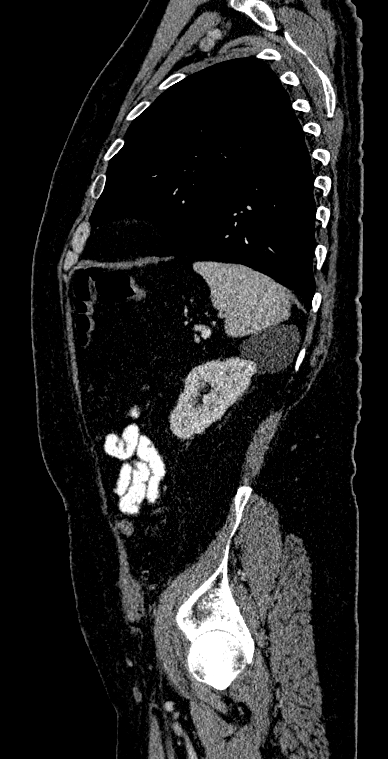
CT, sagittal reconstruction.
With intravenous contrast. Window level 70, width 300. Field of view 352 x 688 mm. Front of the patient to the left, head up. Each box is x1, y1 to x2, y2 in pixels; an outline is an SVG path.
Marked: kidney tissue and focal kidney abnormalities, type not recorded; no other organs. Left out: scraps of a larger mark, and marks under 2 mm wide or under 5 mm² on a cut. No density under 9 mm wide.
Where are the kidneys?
The left renal parenchyma is at x1=168 y1=356 x2=258 y2=441.
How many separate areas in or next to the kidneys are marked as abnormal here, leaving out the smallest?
One.
The left kidney has a focal lesion of 56 by 42 mm, posterior part, outline M275 324L295 325L299 333L300 342L297 351L292 359V362L289 365L278 372H262L256 369L257 366L254 361L242 357L241 347L243 342L251 336V333H256L262 329Z; about 0 HU inside, near water density.